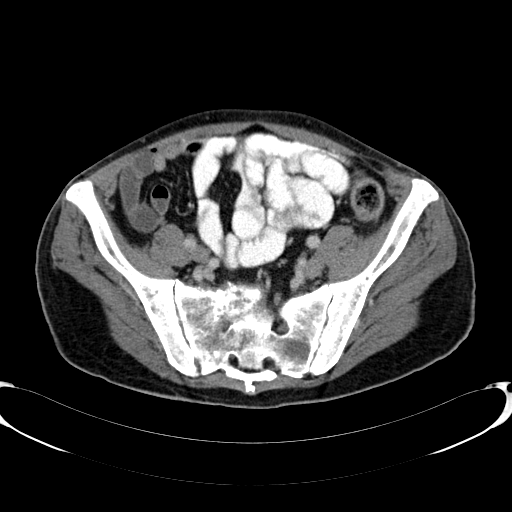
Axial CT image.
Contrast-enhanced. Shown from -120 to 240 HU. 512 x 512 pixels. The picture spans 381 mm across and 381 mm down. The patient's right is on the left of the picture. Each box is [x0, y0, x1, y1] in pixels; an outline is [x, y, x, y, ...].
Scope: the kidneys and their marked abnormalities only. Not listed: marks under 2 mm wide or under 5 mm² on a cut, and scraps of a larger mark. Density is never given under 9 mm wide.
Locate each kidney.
This slice is about 11 cm below the level of the kidneys and shows no kidney.
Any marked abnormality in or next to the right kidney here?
No.
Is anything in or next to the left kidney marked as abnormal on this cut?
No.